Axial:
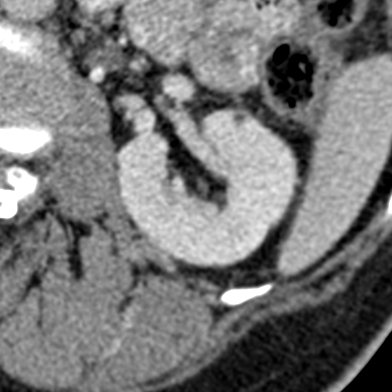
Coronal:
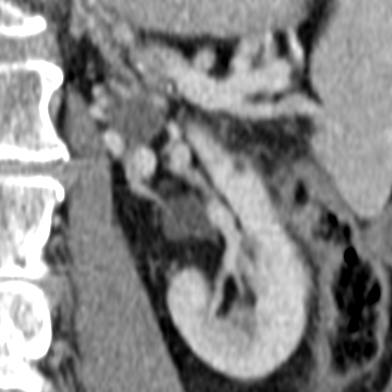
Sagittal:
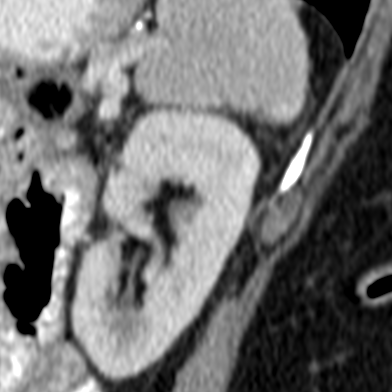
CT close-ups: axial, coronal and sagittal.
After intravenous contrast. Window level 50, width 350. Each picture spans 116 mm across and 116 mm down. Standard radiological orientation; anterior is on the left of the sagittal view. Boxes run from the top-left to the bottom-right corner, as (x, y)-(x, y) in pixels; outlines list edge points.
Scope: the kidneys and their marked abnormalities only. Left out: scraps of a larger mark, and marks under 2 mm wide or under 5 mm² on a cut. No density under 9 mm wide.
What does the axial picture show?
The left renal parenchyma is at (118, 110)-(302, 268).
- The left kidney has a lesion of 5 mm, anterior part, at (231, 108)-(251, 127).
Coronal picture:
The left renal parenchyma is at (164, 121)-(311, 387).
Left renal lesion, at (231, 157)-(250, 175); smaller than 5 mm in this plane.
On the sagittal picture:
The left renal parenchyma is at (67, 106)-(262, 386).
- Left renal lesion, at (109, 157)-(126, 174); under 5 mm on this cut.
The lesion at (231, 108)-(251, 127) (axial), (231, 157)-(250, 175) (coronal) and (109, 157)-(126, 174) (sagittal) is one and the same: left kidney, anterior interpolar region, axial size under 5 mm.